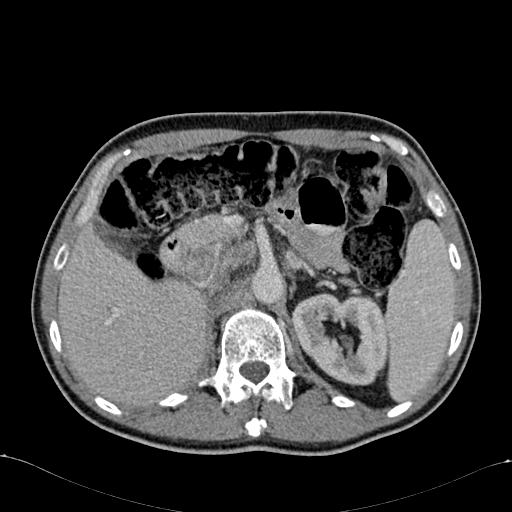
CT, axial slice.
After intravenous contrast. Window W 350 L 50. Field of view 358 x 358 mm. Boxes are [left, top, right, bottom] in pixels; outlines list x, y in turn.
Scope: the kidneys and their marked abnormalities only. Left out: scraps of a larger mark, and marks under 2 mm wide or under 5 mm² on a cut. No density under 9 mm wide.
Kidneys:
The right kidney is absent. Left kidney tissue: [291, 293, 390, 387], at the level of its upper pole.
The left kidney shows no marked focal lesion here.